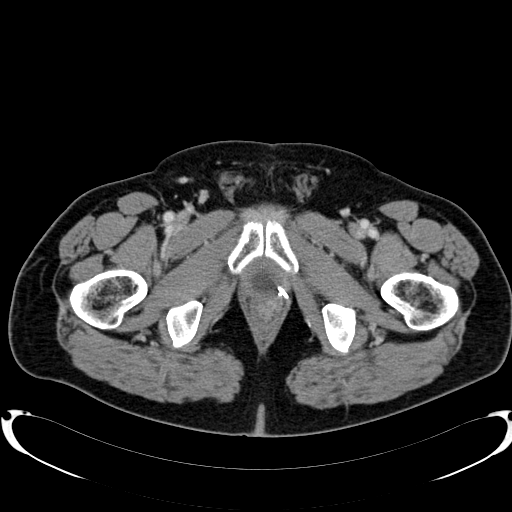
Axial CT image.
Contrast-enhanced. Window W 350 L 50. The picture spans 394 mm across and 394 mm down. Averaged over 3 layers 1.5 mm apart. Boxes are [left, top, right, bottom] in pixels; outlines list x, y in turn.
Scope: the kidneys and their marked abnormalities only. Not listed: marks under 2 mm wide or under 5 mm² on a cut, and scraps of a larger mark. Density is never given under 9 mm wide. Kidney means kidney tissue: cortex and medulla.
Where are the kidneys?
No kidney is on this slice, which lies roughly 21 cm below the level of the kidneys.
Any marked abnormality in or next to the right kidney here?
No.
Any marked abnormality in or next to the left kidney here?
No.